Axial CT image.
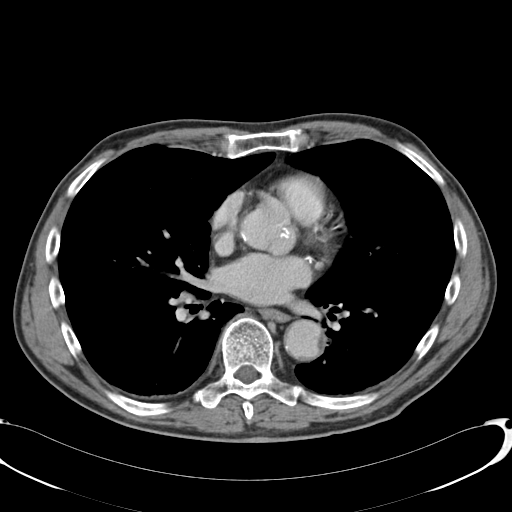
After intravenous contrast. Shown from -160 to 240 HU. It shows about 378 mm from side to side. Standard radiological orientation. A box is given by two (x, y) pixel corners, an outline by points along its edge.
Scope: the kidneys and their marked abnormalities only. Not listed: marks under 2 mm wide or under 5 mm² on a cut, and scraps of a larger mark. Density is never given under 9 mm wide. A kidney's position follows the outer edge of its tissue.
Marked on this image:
This slice is about 13 cm above the level of the kidneys and shows no kidney.